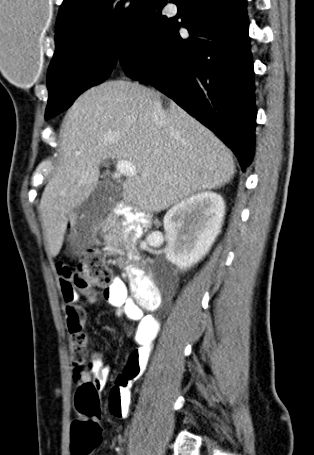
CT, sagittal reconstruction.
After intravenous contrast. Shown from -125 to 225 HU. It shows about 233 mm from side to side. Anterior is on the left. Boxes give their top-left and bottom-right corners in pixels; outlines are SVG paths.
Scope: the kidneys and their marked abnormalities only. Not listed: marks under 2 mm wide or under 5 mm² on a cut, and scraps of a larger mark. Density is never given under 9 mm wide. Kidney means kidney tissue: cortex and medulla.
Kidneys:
Right kidney tissue: x1=162 y1=188 x2=227 y2=272.
No focal abnormality is marked in the right kidney on this image.